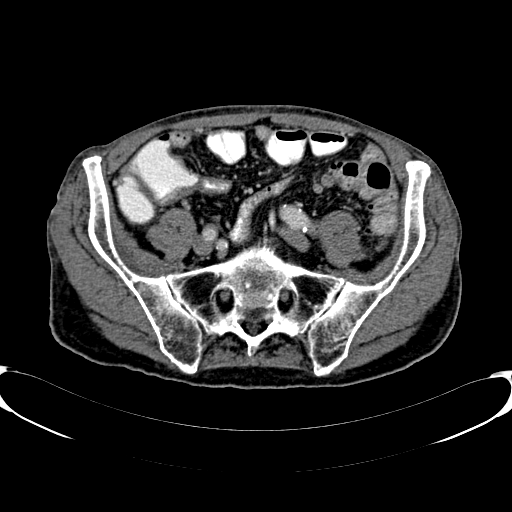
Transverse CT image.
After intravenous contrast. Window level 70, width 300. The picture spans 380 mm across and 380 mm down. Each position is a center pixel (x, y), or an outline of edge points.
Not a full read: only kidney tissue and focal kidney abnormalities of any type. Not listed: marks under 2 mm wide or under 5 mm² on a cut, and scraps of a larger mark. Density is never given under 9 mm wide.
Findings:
The slice lies below the level of the kidneys, by about 10 cm; no kidney tissue is cut.